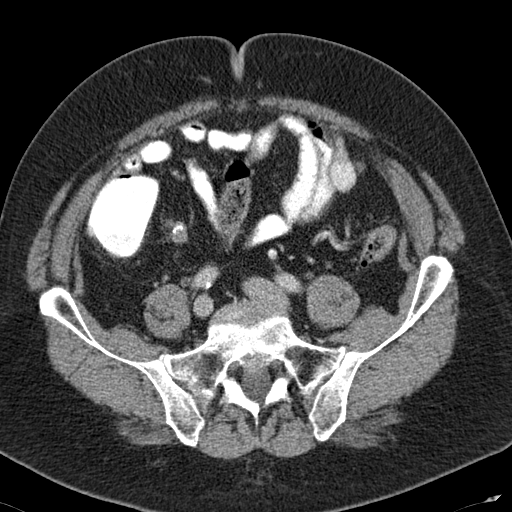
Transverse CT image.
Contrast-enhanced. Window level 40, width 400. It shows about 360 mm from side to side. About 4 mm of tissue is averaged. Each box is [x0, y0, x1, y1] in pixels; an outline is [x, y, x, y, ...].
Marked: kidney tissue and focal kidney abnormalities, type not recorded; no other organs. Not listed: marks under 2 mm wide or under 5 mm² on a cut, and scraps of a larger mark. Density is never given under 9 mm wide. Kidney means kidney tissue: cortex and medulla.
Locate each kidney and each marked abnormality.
The slice lies below the level of the kidneys, by about 7 cm; no kidney tissue is cut.